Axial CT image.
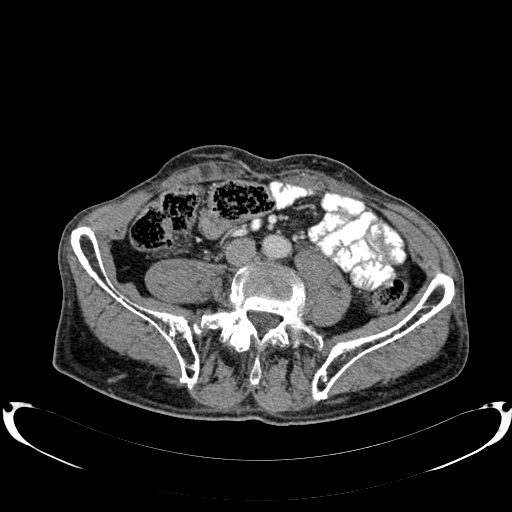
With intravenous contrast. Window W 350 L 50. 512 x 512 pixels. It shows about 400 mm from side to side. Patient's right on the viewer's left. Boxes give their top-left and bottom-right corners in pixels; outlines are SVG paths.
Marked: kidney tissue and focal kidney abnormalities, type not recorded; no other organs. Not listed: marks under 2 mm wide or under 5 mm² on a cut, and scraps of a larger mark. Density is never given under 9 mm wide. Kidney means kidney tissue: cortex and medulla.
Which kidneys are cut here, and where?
This slice is less than 3 cm below the level of the kidneys and shows no kidney.
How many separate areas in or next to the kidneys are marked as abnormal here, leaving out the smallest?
None.